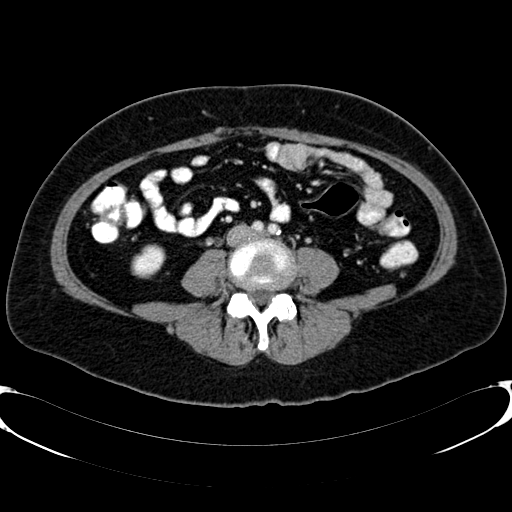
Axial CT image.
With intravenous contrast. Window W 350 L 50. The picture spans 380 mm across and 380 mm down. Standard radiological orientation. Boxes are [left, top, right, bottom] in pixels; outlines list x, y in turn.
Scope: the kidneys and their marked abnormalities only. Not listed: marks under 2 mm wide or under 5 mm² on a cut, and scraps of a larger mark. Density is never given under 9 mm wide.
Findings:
Right kidney tissue: [130, 242, 167, 278], cut through its lower pole. No left kidney on this image.
The right kidney shows no marked lesion here.